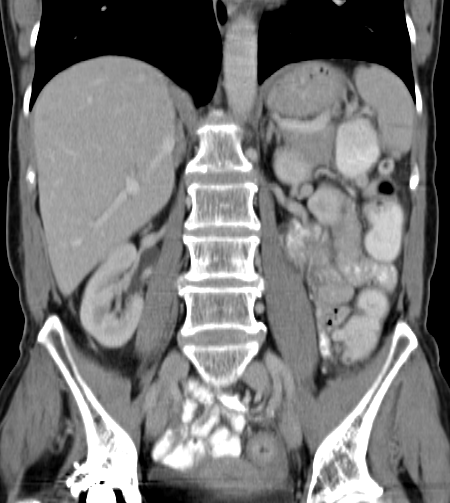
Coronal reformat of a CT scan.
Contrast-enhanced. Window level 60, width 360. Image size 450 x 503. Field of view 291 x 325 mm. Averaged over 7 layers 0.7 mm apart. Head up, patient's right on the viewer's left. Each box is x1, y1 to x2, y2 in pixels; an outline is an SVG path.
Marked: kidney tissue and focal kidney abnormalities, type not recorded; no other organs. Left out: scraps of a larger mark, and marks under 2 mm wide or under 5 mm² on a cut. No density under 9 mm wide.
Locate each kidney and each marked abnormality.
Right kidney tissue: outline M124 243L133 244L136 249V257L134 259L135 261L130 266L129 270L131 272H134V275L127 289L122 292L119 299H115L112 302L111 307L113 310L115 311L118 307V302L120 308H124L130 297L141 291L143 295V315L139 326L130 340L120 348L110 349L101 345L92 337L89 336L80 321L79 312L83 294L94 271L111 251Z. Left kidney tissue: in two parts, outline M279 149H291L299 153L309 163L313 165L314 169L313 180L295 184H286L280 181L277 178L274 169L275 155Z and outline M323 184H328L333 187L339 195L342 203L340 217L337 223L330 228L325 227L320 223L314 214L310 211V208L308 206L311 196L318 189V186Z.
The left kidney shows no marked abnormality here.